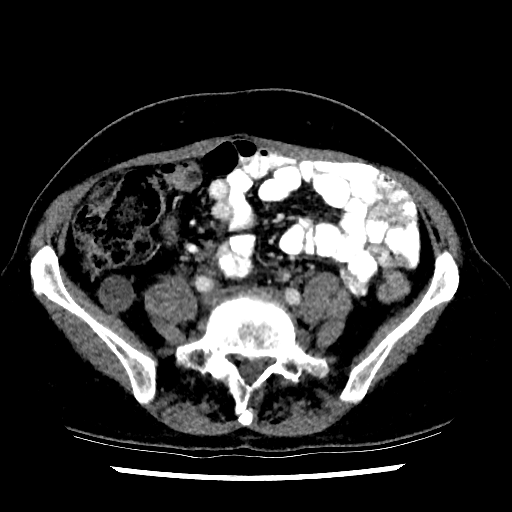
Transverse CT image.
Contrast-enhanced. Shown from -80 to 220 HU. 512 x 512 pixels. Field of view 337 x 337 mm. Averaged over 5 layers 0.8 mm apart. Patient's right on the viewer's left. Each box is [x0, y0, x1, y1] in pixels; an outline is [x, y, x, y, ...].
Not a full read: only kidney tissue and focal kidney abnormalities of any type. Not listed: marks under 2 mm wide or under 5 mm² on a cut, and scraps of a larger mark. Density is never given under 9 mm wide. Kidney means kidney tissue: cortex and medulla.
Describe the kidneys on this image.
This slice is about 4 cm below the level of the kidneys and shows no kidney.